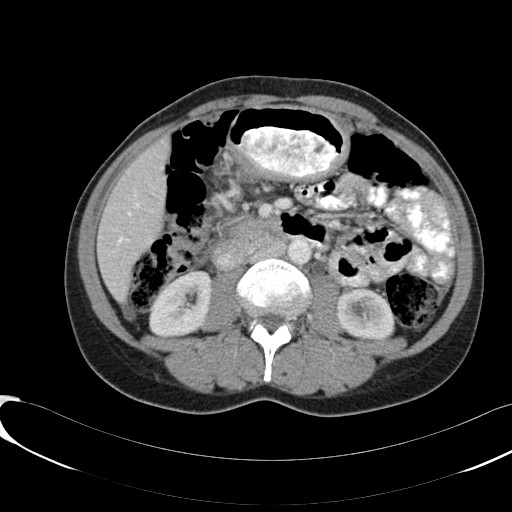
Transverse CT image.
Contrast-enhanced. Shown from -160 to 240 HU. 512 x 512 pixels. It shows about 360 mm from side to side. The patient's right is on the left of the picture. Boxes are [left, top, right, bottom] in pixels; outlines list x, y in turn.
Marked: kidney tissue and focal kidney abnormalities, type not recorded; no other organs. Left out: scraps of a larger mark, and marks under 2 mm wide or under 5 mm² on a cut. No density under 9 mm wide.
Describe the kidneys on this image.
Right kidney tissue: outline [196, 271, 206, 273, 210, 277, 210, 303, 208, 314, 206, 315, 205, 324, 198, 330, 193, 331, 189, 334, 184, 334, 183, 336, 162, 336, 161, 334, 152, 331, 152, 306, 154, 305, 158, 297, 161, 295, 161, 293, 164, 291, 165, 287, 168, 284, 173, 283, 179, 277, 184, 276, 189, 272], at the level of its lower third. Left kidney tissue: outline [357, 289, 373, 290, 374, 292, 381, 294, 387, 300, 391, 312, 394, 316, 393, 336, 386, 338, 385, 340, 370, 340, 369, 338, 358, 338, 351, 336, 344, 330, 344, 328, 341, 326, 340, 321, 338, 320, 338, 304, 340, 303, 340, 299, 343, 294, 350, 293, 353, 290], cut through its lower third.
- Abnormality of the left kidney, anteromedial part, 8 x 4 mm, at [341, 287, 354, 295].
No focal abnormality is marked in the right kidney on this image.